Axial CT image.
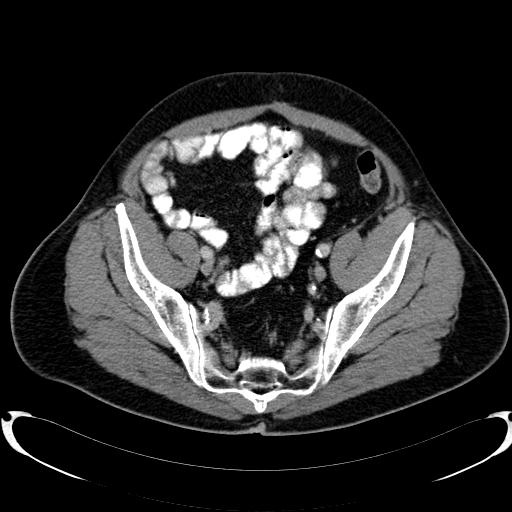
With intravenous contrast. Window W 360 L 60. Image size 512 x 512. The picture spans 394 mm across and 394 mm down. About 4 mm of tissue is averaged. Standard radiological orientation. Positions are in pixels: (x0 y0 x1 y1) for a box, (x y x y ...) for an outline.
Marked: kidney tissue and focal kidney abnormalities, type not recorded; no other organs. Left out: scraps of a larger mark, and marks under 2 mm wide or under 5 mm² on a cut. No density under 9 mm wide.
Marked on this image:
This slice is roughly 11 cm below the level of the kidneys and shows no kidney.